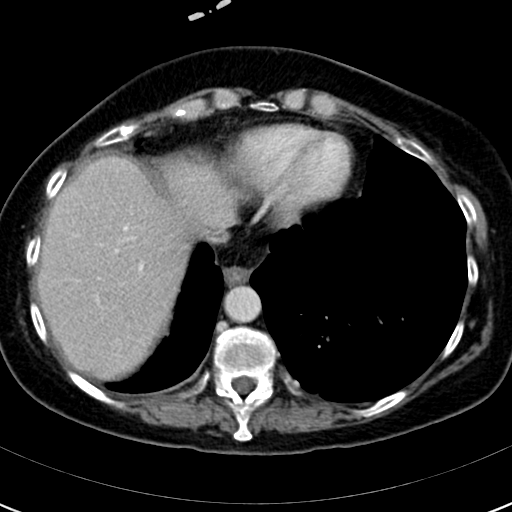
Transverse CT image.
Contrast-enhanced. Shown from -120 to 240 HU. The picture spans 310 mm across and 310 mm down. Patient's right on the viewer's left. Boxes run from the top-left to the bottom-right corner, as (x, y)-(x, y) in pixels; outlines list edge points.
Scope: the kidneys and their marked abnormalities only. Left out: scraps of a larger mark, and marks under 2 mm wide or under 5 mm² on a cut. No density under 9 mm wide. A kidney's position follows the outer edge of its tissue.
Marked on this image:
No kidney is on this slice, which lies roughly 5 cm above the level of the kidneys.